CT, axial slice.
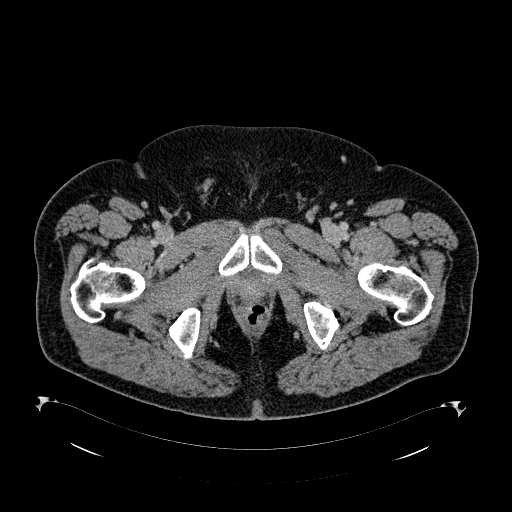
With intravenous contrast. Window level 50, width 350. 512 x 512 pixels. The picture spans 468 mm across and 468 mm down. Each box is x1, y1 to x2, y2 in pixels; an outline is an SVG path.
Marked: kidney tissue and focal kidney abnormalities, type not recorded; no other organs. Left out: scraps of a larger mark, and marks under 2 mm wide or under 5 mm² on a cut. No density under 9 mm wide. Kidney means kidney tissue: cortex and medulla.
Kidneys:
The slice lies below the level of the kidneys, by roughly 25 cm; no kidney tissue is cut.